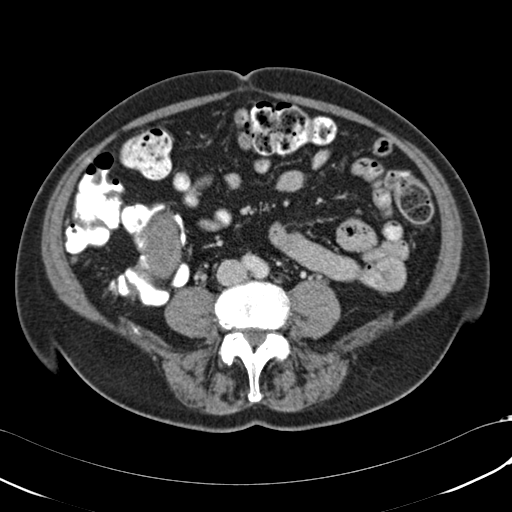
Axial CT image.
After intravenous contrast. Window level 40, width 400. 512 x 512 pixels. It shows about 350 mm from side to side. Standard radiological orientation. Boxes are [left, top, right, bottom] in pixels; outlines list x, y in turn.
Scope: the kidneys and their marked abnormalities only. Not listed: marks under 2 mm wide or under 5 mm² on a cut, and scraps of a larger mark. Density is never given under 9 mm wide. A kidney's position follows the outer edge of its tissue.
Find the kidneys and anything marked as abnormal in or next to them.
This slice is less than 3 cm below the level of the kidneys and shows no kidney.